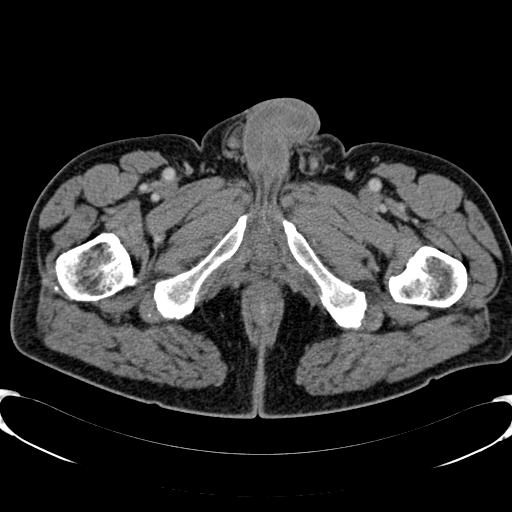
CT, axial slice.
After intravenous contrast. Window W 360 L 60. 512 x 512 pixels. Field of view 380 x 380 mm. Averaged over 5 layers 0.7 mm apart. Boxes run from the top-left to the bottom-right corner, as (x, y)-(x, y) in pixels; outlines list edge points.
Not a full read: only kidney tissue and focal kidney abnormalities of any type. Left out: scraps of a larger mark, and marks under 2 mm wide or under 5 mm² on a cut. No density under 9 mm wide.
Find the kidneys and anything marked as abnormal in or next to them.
No kidney is on this slice, which lies about 22 cm below the level of the kidneys.